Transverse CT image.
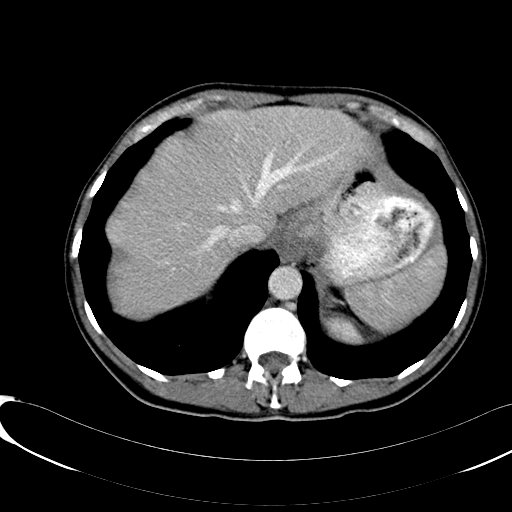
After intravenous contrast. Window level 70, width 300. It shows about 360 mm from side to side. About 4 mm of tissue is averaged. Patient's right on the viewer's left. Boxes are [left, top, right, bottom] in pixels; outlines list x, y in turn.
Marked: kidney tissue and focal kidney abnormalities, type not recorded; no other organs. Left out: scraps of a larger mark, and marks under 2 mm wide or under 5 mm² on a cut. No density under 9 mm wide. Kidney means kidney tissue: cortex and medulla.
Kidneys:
No right kidney on this image. Left kidney [327, 316, 361, 342], cut through its upper third.
No lesion is recorded in the left kidney on this cut.